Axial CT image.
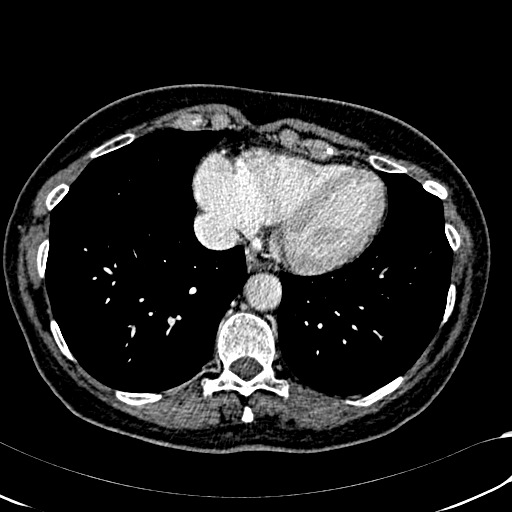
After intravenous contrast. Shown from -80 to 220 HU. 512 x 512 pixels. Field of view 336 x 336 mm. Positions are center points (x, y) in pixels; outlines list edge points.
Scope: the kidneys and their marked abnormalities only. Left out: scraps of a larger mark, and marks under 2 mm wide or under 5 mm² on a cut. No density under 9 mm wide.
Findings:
The slice lies above the level of the kidneys, by about 6 cm; no kidney tissue is cut.